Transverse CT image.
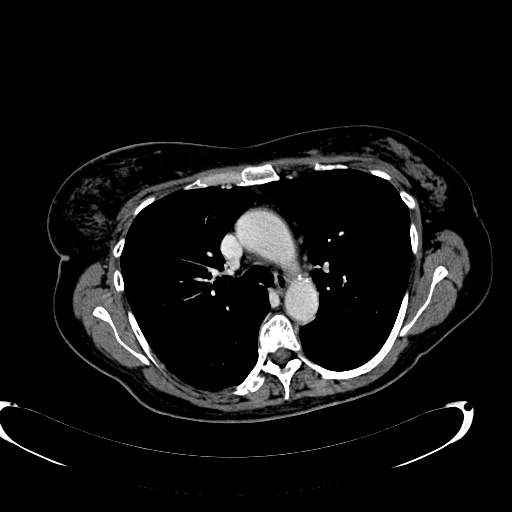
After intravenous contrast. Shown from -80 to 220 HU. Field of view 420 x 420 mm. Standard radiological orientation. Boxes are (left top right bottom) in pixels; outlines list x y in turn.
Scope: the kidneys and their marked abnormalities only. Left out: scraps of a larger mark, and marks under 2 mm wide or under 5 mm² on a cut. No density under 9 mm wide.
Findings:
This slice is about 16 cm above the level of the kidneys and shows no kidney.